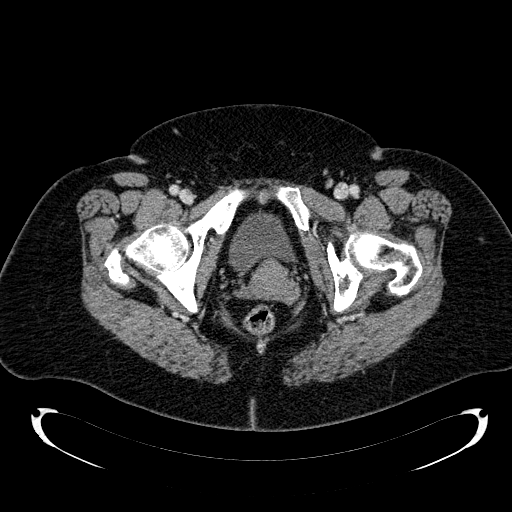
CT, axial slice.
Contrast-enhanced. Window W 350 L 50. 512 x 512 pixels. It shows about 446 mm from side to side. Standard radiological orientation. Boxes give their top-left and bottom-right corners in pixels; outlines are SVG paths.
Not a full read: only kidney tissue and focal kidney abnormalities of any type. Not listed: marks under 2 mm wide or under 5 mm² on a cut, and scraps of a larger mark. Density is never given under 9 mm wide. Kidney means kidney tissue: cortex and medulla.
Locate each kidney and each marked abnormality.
This slice is roughly 16 cm below the level of the kidneys and shows no kidney.